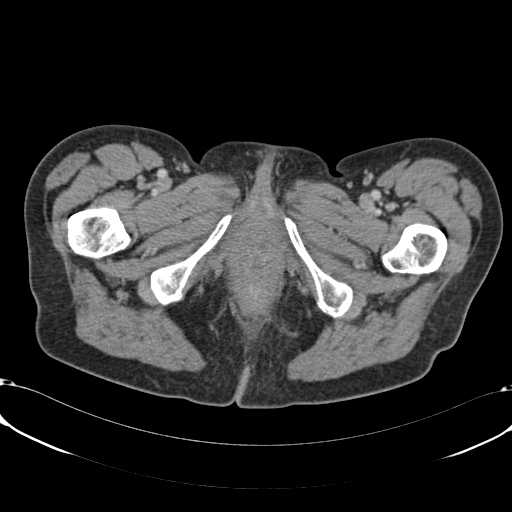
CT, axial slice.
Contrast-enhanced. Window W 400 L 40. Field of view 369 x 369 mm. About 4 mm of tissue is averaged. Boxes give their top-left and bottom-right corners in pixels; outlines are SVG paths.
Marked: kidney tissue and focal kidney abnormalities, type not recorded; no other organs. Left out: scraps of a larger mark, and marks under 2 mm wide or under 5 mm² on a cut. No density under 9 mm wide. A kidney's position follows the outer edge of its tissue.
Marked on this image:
The slice lies below the level of the kidneys, by about 21 cm; no kidney tissue is cut.